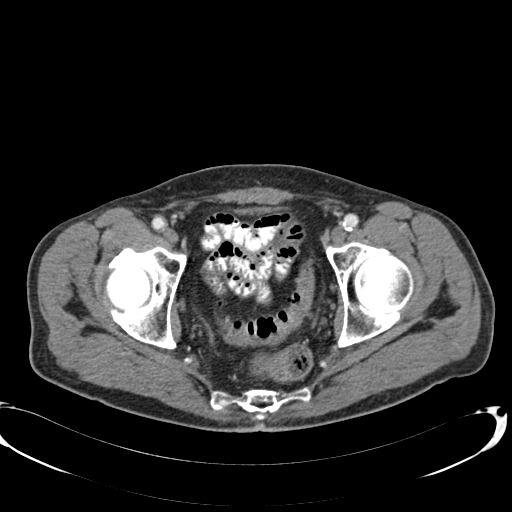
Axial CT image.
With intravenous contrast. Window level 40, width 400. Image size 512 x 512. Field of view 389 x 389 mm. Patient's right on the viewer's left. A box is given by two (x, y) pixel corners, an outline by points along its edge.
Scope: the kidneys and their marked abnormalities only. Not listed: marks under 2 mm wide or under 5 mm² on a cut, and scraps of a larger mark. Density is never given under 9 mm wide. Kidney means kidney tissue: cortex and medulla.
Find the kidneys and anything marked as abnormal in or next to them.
No kidney is on this slice, which lies about 15 cm below the level of the kidney.